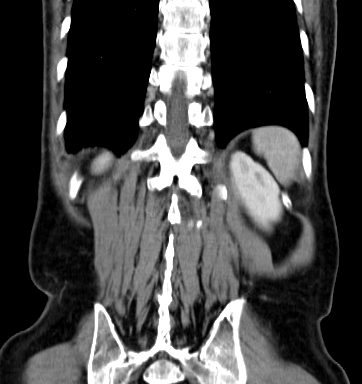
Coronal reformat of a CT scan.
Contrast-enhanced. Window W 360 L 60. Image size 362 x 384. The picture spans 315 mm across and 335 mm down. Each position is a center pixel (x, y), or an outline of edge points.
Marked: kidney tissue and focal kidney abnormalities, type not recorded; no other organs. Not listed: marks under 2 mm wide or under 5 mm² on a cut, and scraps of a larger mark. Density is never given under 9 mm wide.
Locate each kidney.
Right kidney tissue: outline (103, 152) (110, 152) (111, 155) (110, 163) (108, 165) (108, 170) (105, 172) (94, 173) (91, 169) (93, 161) (96, 160). Left kidney tissue: outline (235, 151) (246, 152) (252, 160) (260, 163) (269, 172) (277, 184) (276, 185) (281, 198) (282, 210) (281, 215) (278, 218) (279, 220) (277, 220) (269, 226) (268, 229) (258, 227) (259, 225) (255, 223) (253, 217) (247, 213) (246, 208) (241, 201) (238, 192) (234, 188) (229, 162) (232, 157) (232, 153).
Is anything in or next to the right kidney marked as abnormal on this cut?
No. No focal abnormality is marked in the right kidney on this image.
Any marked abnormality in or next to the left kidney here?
No. No lesion is recorded in the left kidney on this cut.